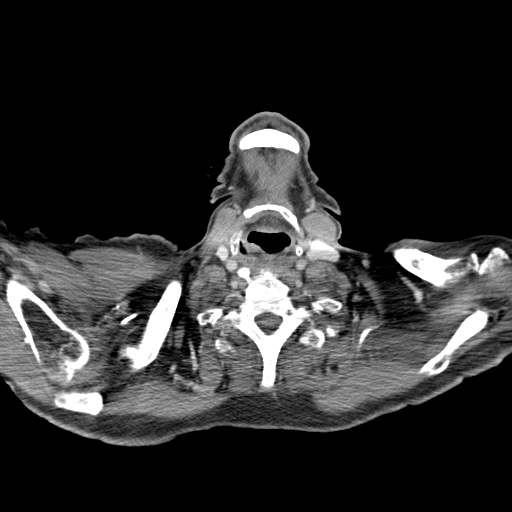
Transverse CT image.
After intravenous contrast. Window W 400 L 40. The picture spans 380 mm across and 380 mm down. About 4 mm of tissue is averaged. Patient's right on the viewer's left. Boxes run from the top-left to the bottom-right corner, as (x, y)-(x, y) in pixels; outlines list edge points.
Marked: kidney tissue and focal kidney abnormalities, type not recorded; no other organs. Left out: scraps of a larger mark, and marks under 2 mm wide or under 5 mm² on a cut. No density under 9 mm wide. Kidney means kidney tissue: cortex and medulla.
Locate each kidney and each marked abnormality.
No kidney is on this slice, which lies about 28 cm above the level of the kidney.